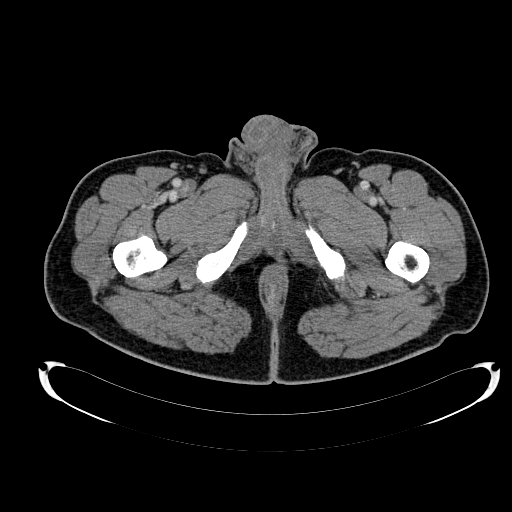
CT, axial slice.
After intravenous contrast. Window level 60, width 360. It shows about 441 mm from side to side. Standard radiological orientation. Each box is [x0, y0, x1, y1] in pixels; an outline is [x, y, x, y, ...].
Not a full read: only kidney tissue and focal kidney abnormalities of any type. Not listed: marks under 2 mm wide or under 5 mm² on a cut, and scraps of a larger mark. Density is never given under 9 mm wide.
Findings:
The slice lies below the level of the kidneys, by about 23 cm; no kidney tissue is cut.